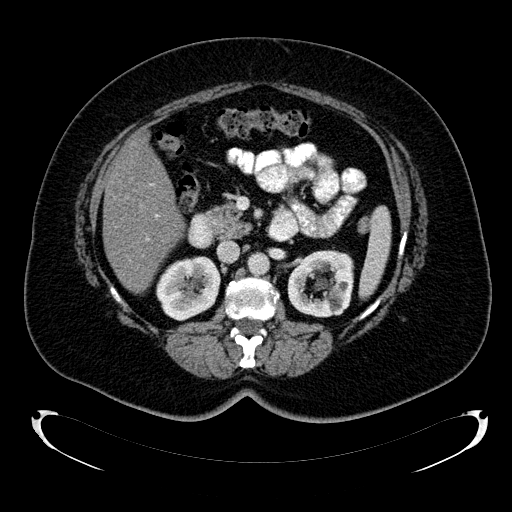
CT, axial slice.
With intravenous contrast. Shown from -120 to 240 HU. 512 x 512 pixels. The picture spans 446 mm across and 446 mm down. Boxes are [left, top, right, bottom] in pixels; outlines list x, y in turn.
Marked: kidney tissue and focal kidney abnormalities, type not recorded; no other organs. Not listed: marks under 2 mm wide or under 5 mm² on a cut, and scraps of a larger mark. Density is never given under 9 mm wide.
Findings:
Right kidney tissue: [155, 255, 222, 323]. Left kidney [286, 248, 356, 319].
The left kidney has a lesion of 16 by 14 mm, posterolateral part, at [327, 294, 344, 313]; about 30 HU inside, darker than the nearby kidney tissue (about 145 HU). Lesion of the left kidney, lateral part, 10 by 9 mm, at [337, 280, 350, 292].
No lesion is recorded in the right kidney on this cut.